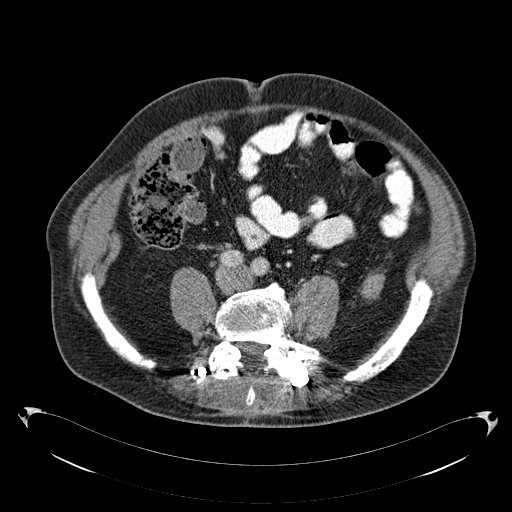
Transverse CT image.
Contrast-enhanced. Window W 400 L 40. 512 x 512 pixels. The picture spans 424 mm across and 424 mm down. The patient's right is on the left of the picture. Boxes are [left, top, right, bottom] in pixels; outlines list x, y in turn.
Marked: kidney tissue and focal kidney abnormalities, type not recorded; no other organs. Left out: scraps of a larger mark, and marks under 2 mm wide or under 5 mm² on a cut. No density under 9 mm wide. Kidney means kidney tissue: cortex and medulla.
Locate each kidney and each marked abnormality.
The slice lies below the level of the kidney, by roughly 4 cm; no kidney tissue is cut.